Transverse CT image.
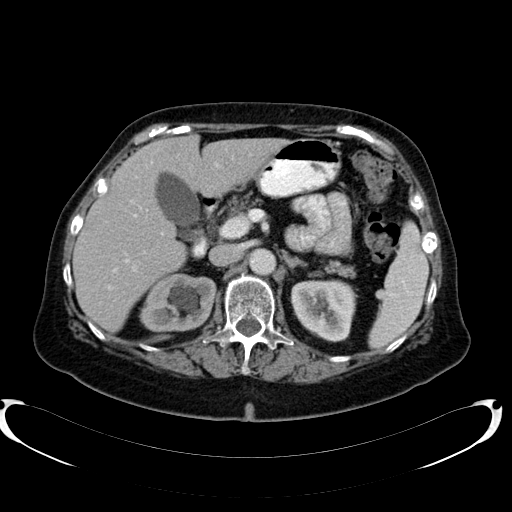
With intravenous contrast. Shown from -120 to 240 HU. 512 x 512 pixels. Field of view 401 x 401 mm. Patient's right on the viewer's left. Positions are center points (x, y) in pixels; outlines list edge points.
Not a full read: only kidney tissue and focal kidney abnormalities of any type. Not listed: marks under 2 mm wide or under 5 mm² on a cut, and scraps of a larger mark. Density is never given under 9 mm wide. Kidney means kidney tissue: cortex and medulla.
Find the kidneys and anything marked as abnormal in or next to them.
Right kidney tissue: outline (172, 274) (184, 274) (190, 278) (210, 278) (209, 279) (213, 280) (216, 284) (216, 296) (214, 298) (213, 306) (208, 317) (203, 323) (195, 327) (193, 330) (156, 332) (149, 329) (144, 324) (142, 320) (142, 311) (147, 302) (148, 296) (155, 285) (160, 280). Left kidney tissue: outline (305, 281) (340, 281) (349, 285) (354, 291) (355, 312) (352, 316) (350, 333) (346, 340) (324, 340) (323, 338) (310, 332) (301, 324) (295, 314) (294, 307) (292, 306) (291, 292) (292, 287) (297, 283), cut through its upper pole.
No focal lesion is recorded in either kidney on this cut.